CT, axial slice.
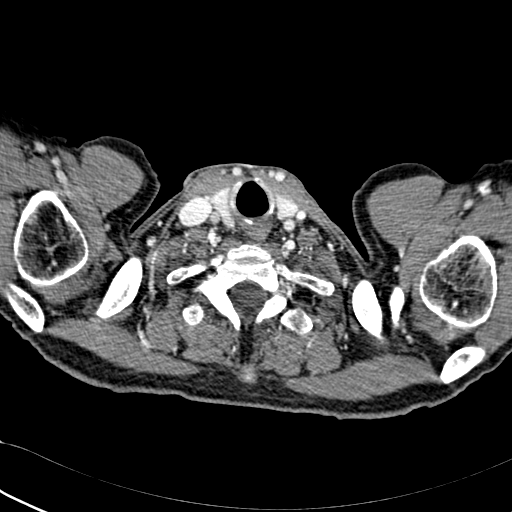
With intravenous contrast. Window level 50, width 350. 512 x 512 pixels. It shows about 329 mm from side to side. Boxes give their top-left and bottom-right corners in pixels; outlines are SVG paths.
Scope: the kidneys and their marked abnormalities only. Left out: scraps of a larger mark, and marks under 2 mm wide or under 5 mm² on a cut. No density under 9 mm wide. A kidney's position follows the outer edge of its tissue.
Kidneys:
The slice lies above the level of the kidney, by roughly 28 cm; no kidney tissue is cut.